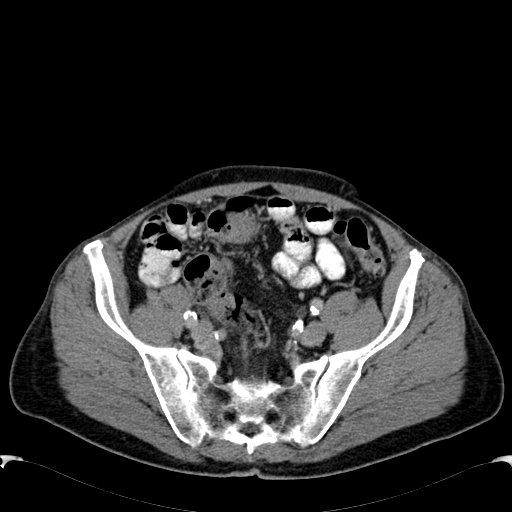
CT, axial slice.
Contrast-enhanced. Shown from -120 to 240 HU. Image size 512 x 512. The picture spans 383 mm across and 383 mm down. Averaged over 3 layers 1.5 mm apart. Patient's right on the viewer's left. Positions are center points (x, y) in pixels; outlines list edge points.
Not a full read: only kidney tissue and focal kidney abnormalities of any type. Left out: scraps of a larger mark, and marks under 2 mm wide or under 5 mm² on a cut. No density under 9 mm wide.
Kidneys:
This slice is about 9 cm below the level of the kidneys and shows no kidney.